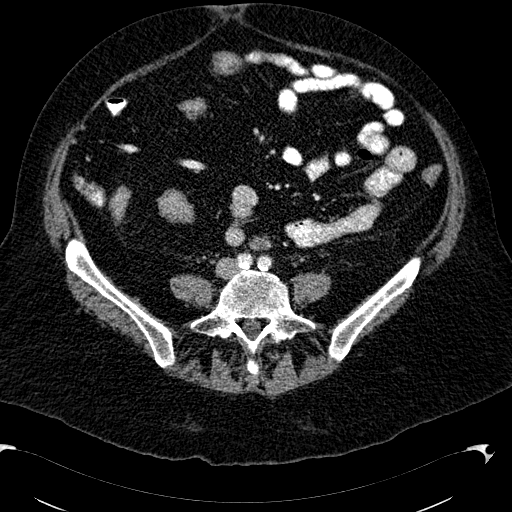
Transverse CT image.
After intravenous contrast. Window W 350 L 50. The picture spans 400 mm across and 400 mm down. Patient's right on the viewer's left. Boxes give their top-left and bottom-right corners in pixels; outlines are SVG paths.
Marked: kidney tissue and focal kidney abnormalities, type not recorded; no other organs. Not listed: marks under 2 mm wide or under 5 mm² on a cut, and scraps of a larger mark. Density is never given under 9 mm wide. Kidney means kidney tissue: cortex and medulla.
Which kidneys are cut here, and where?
The slice lies below the level of the kidneys, by roughly 3 cm; no kidney tissue is cut.
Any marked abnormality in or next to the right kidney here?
No.
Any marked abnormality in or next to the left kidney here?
No.